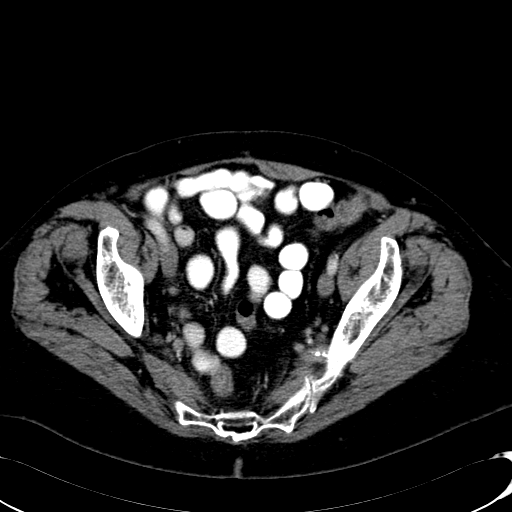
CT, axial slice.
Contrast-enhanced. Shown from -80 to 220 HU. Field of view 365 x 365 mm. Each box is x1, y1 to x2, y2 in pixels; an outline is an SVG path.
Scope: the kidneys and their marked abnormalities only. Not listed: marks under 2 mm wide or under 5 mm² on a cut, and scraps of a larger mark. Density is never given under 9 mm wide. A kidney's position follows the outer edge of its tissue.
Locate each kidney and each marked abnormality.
This slice is roughly 9 cm below the level of the kidneys and shows no kidney.